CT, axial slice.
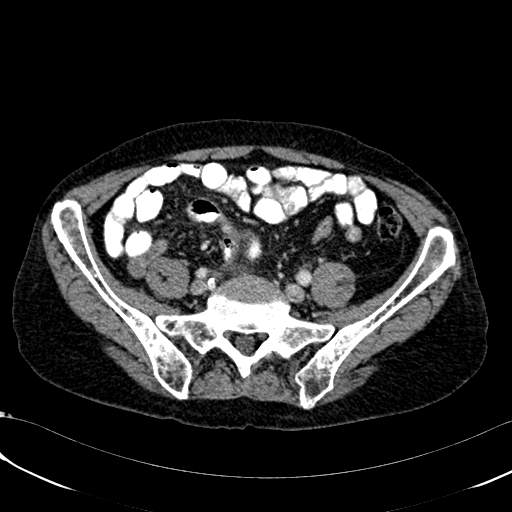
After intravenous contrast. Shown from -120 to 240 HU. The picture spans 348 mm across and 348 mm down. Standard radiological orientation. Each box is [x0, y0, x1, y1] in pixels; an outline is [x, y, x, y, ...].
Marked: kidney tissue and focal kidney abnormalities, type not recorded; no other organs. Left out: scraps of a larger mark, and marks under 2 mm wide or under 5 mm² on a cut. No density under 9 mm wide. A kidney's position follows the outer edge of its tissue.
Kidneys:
This slice is about 5 cm below the level of the kidneys and shows no kidney.